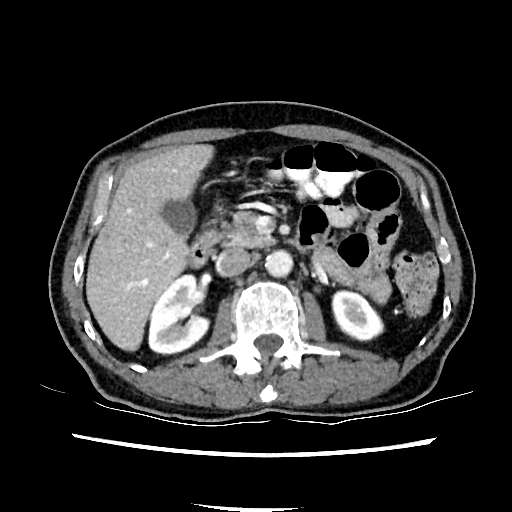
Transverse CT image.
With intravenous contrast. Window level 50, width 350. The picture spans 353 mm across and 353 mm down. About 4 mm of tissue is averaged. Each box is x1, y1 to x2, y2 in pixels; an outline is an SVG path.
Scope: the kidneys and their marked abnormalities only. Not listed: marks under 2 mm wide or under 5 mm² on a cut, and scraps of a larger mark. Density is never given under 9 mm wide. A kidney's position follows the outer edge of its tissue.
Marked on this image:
Right kidney tissue: outline M185 275H190L196 278L195 297L193 302L191 303V306L189 304L188 306V310L186 306V308H184L181 314L180 321L178 322L182 325H185L187 322H190L191 318H193L194 316H203L204 318L209 319V328L207 329L205 335L199 341L195 342L187 350L172 355L157 353L152 350L149 345V329L151 325L152 310L154 309L155 303L160 298L161 294L171 285V283Z; the slice crosses its middle third. Left kidney tissue: outline M341 290H347L348 292L360 294L367 300L368 304L376 310L377 314L381 319V322L383 323V331L379 335L375 336L374 338L368 339L367 341H363L362 339H357L353 336L348 335L346 332L342 331L339 328L334 316V311L332 310V297L336 292H340Z, at the level of its lower third.
No focal abnormality is marked in either kidney on this image.